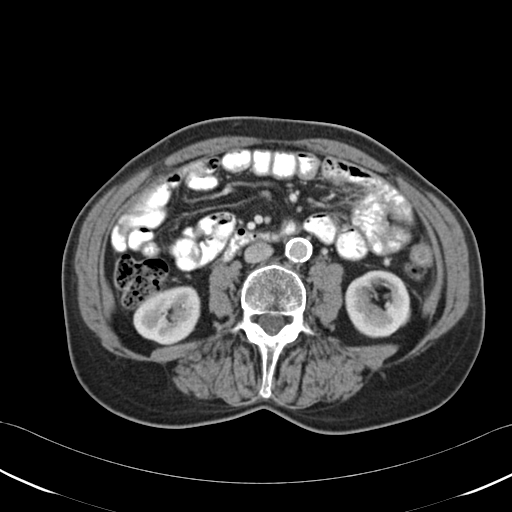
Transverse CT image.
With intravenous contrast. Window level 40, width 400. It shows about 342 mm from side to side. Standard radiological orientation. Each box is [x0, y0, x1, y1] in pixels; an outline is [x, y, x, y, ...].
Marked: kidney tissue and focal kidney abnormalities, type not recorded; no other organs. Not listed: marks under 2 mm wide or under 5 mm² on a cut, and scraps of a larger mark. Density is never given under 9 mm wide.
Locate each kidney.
Right kidney tissue: outline [178, 286, 192, 287, 193, 289, 195, 289, 199, 296, 199, 303, 201, 304, 201, 307, 199, 308, 198, 322, 196, 323, 193, 331, 183, 340, 179, 341, 178, 343, 172, 344, 156, 343, 150, 338, 142, 337, 134, 324, 134, 314, 141, 306, 142, 302, 149, 299, 156, 292, 173, 289, 174, 287], cut through its lower third. Left kidney tissue: outline [377, 270, 391, 272, 397, 275, 403, 281, 409, 293, 411, 311, 408, 320, 401, 327, 395, 332, 382, 337, 369, 336, 358, 330, 350, 318, 346, 303, 348, 289, 353, 281, 357, 280, 362, 274].
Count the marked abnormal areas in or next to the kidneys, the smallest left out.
None to list on this cut.
The right kidney shows no marked focal abnormality here.